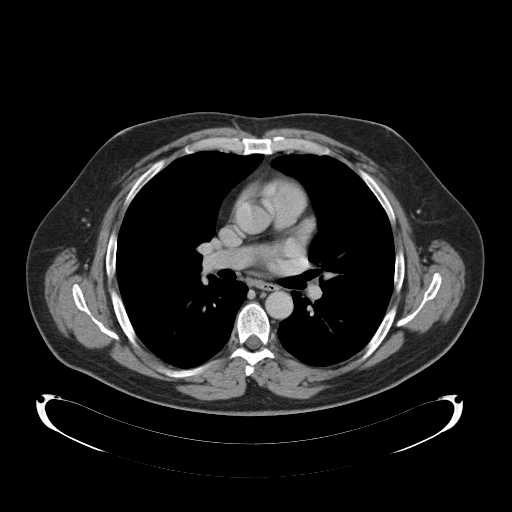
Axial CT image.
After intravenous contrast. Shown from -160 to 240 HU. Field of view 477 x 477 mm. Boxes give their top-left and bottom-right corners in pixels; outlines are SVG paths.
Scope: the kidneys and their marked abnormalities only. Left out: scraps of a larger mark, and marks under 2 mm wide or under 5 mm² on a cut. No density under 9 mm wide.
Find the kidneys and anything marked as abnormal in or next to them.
No kidney is on this slice, which lies about 15 cm above the level of the kidneys.